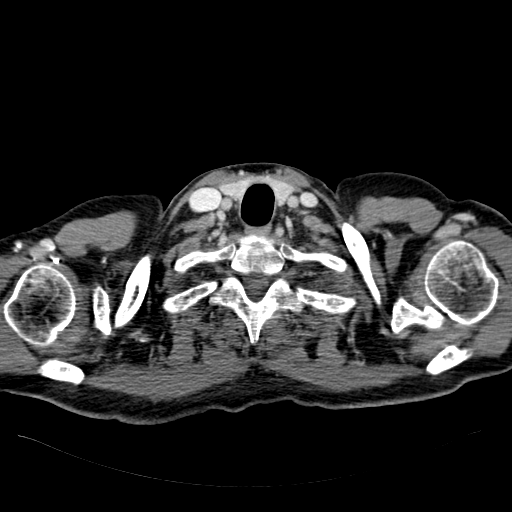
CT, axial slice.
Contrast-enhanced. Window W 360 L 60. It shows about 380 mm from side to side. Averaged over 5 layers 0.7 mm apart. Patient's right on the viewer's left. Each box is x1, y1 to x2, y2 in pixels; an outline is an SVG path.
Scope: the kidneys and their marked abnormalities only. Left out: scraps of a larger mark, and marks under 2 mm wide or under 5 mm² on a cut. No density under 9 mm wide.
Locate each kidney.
The slice lies above the level of the kidneys, by roughly 27 cm; no kidney tissue is cut.
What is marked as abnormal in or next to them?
None.